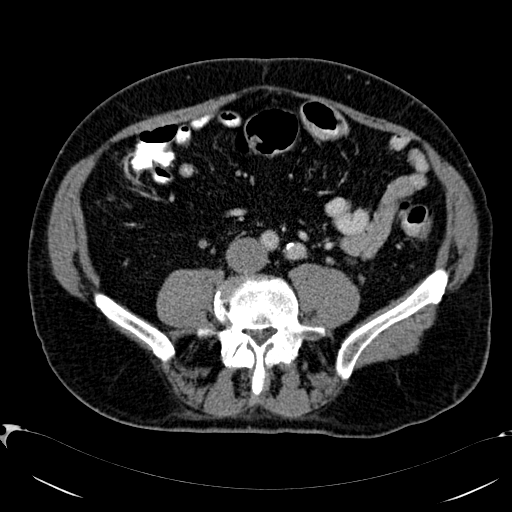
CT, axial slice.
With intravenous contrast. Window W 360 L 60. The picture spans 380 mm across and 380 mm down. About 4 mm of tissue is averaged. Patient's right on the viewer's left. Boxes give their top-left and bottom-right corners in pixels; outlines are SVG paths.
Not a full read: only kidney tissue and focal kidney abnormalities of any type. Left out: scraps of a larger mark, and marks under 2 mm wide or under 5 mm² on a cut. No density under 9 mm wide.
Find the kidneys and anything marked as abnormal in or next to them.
The slice lies below the level of the kidney, by about 4 cm; no kidney tissue is cut.